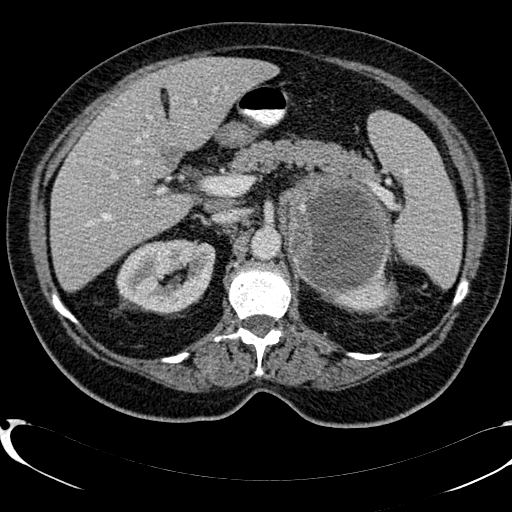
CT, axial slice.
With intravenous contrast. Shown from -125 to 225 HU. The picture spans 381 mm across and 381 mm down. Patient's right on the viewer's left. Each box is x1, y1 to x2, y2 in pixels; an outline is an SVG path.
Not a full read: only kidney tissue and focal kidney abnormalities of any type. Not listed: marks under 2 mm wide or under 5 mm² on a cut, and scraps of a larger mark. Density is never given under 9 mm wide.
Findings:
Right kidney tissue: x1=115 y1=239 x2=217 y2=315. Left kidney tissue: outline M374 274L384 278V287L386 288L387 292L386 297L384 298L383 304L374 312H357L354 308L348 306L341 307L335 304L334 297L337 294H340L341 292H344L348 289H354L357 286L362 285L364 282L369 280Z.
[{"finding": "mass next to the left kidney", "size": "88 by 72 mm", "density": "about 30 HU inside, lower than the kidney tissue beside it (about 100 HU)", "notes": "more likely adrenal than renal", "location": "outline M319 175H333L344 178L369 193L377 204L386 230L385 248L383 252L382 261L373 276L366 282L342 292H328L316 288L298 270L293 260L291 252L289 222L290 201L293 191L295 187L301 182L308 178Z"}]